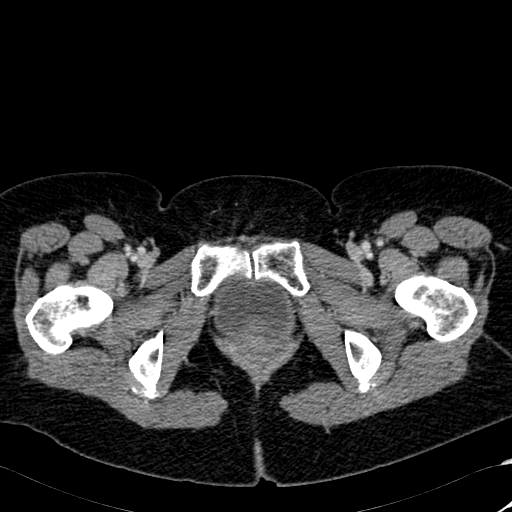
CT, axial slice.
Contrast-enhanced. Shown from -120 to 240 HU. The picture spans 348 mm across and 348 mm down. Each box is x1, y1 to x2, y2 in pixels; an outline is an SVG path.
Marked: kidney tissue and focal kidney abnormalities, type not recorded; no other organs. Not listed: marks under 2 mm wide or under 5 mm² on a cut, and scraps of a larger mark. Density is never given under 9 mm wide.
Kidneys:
No kidney is on this slice, which lies about 16 cm below the level of the kidneys.